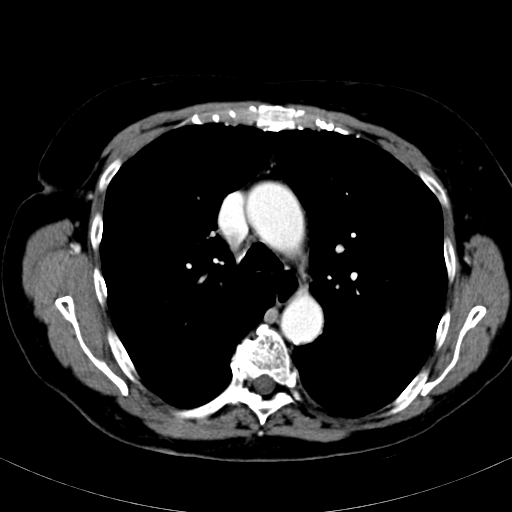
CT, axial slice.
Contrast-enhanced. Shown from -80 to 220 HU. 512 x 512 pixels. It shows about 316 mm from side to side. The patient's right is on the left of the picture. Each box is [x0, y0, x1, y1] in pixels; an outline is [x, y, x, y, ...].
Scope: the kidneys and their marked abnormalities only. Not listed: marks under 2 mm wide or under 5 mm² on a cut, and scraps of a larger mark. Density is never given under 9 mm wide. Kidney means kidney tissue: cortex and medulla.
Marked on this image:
No kidney is on this slice, which lies about 11 cm above the level of the kidneys.